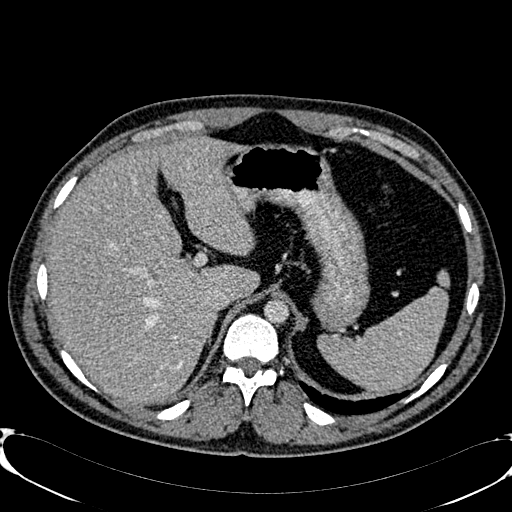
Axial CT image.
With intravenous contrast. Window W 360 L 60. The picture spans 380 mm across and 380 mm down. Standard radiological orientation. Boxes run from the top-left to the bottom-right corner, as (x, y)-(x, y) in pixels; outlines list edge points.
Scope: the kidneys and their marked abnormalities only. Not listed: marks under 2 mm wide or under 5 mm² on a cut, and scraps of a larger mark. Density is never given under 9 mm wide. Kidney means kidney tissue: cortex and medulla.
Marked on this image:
This slice is less than 3 cm above the level of the kidneys and shows no kidney.